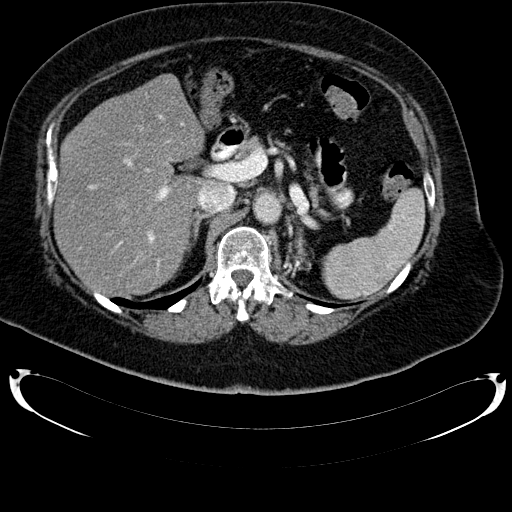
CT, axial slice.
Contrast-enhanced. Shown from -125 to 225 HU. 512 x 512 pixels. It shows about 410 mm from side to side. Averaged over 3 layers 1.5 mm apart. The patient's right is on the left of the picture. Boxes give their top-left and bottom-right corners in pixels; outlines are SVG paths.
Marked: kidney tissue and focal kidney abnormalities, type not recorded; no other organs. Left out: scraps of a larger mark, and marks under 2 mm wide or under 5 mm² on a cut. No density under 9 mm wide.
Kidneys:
The slice lies above the level of the kidney, by less than 3 cm; no kidney tissue is cut.